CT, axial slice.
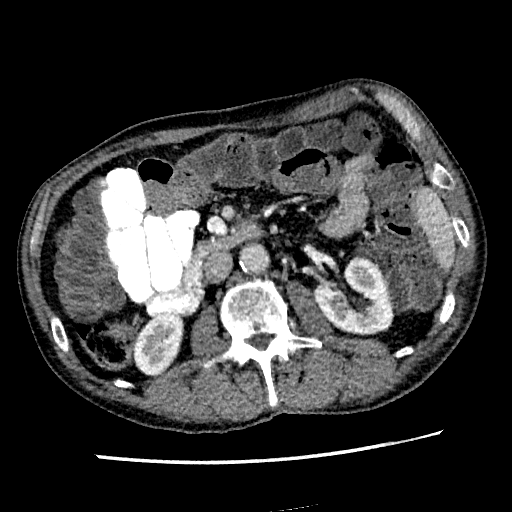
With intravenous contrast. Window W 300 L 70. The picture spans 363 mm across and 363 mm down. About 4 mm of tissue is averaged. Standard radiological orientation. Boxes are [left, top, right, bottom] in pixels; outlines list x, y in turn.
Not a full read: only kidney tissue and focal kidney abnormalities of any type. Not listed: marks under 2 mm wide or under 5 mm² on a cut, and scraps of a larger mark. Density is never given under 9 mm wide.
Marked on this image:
The right renal parenchyma is at [132, 313, 185, 377], at the level of its lower pole. The left renal parenchyma is at [313, 257, 394, 335].
No abnormality is recorded in either kidney on this cut.